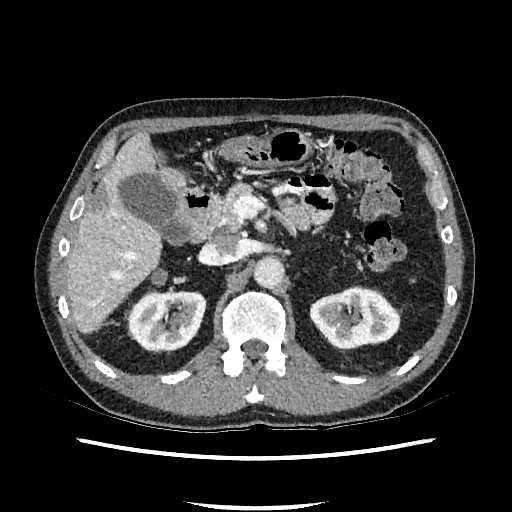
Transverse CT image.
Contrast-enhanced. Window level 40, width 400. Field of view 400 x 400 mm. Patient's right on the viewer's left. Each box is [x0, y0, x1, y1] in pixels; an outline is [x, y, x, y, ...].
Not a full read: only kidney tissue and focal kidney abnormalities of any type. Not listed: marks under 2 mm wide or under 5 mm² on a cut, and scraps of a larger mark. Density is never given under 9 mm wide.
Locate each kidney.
Right kidney tissue: outline [153, 292, 161, 294, 168, 292, 198, 293, 204, 298, 206, 302, 204, 316, 202, 317, 200, 328, 198, 329, 197, 333, 186, 345, 178, 348, 177, 350, 158, 351, 146, 349, 135, 339, 133, 339, 131, 333, 129, 332, 129, 316, 131, 315, 133, 307, 147, 293]. Left kidney tissue: outline [356, 287, 370, 289, 371, 291, 376, 291, 380, 293, 390, 303, 391, 306, 396, 308, 399, 315, 398, 329, 392, 337, 388, 340, 385, 340, 384, 342, 374, 344, 363, 344, 362, 346, 355, 348, 338, 348, 330, 343, 330, 341, 320, 332, 314, 322, 312, 321, 311, 306, 321, 298, 331, 296, 332, 294, 341, 293, 346, 291, 347, 289], at the level of its upper pole.
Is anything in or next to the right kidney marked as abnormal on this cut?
Yes. The right kidney has an abnormality of 15 mm, anterior part, at [149, 267, 169, 288]; mean about 40 HU, darker than the nearby kidney tissue (about 150 HU).
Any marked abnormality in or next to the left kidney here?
No. No focal abnormality is marked in the left kidney on this image.